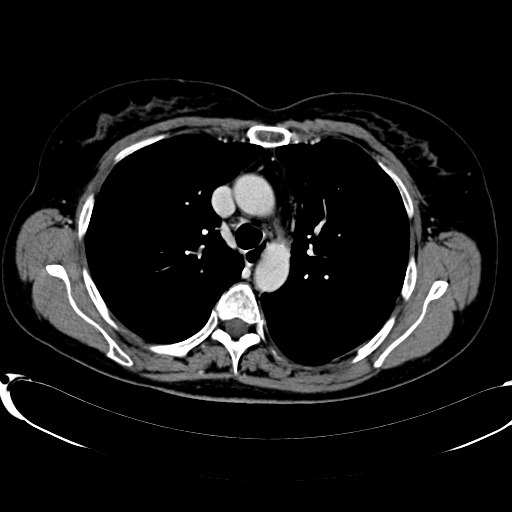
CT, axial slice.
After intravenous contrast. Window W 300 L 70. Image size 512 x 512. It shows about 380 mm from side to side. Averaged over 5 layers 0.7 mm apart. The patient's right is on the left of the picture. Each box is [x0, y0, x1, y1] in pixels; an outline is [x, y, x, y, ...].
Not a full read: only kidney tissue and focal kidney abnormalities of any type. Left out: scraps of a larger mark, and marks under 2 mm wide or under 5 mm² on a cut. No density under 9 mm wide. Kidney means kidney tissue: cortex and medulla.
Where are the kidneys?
The slice lies above the level of the kidneys, by roughly 21 cm; no kidney tissue is cut.
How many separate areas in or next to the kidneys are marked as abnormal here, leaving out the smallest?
None.